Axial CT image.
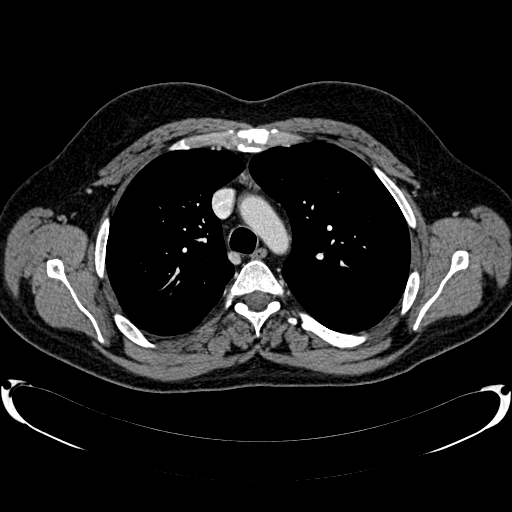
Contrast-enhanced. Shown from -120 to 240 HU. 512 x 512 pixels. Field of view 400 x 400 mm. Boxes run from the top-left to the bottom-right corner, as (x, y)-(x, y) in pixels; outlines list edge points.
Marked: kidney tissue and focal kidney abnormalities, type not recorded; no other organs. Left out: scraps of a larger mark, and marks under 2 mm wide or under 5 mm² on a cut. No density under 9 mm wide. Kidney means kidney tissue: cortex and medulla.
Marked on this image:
This slice is about 21 cm above the level of the kidneys and shows no kidney.